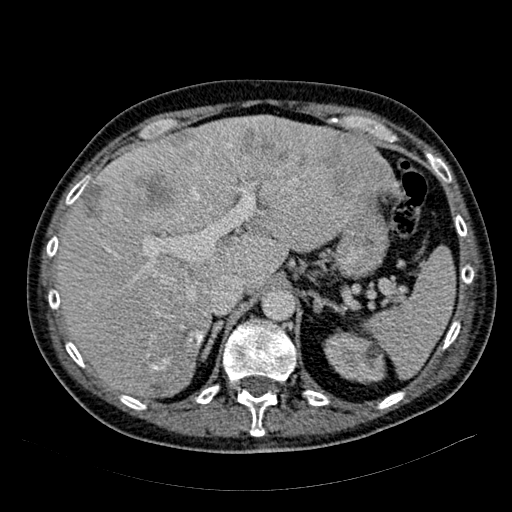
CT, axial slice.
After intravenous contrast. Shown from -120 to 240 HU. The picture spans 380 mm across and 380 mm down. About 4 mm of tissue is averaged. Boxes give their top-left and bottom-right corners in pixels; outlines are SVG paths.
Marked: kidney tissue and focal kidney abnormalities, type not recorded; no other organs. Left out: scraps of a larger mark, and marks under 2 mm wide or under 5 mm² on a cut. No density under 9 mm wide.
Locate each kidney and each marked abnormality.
No right kidney on this image. Left kidney tissue: outline M340 333H347L357 336L368 343V348L363 356L366 359L373 360L381 355L385 367V375L380 380L366 383L350 381L344 378L338 370L330 365L328 357H326V342L331 337Z, at the level of its upper pole.
The left kidney has a lesion of 14 by 12 mm, lateral part, at x1=362 y1=343 x2=382 y2=361; attenuation near 5 HU, close to water in density.